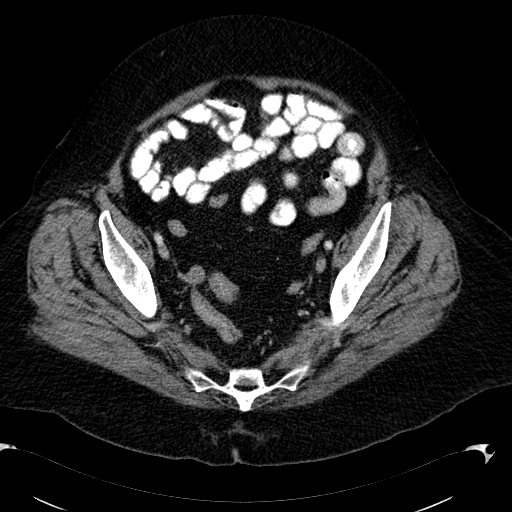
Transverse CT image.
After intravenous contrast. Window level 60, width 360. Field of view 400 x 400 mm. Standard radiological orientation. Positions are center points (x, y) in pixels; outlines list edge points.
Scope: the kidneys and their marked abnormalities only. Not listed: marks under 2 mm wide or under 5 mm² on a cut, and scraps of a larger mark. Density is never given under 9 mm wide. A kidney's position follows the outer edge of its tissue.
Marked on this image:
This slice is roughly 12 cm below the level of the kidneys and shows no kidney.